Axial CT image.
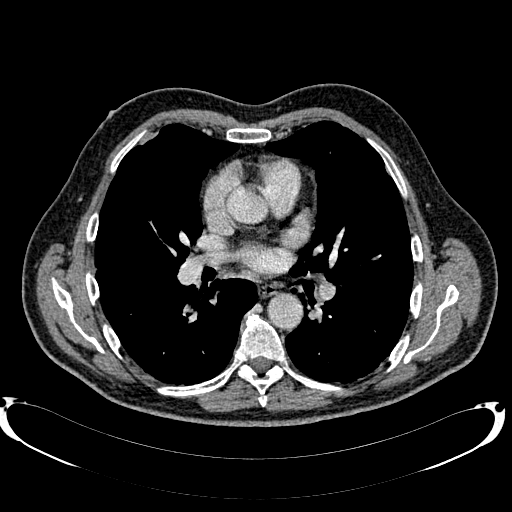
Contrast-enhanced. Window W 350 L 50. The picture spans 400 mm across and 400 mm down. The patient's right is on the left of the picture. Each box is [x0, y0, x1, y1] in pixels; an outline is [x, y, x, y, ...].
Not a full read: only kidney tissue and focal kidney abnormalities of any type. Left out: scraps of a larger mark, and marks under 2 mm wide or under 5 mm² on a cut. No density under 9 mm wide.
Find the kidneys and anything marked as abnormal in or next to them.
The slice lies above the level of the kidneys, by about 12 cm; no kidney tissue is cut.